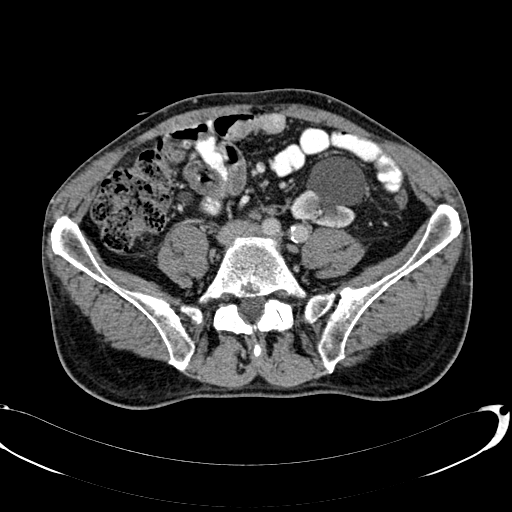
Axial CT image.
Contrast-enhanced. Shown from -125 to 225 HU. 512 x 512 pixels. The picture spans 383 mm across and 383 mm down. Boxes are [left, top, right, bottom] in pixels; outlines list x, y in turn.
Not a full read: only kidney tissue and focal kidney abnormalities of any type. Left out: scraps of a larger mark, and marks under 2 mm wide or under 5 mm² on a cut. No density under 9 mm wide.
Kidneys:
The right kidney is not seen on this cut. The left renal parenchyma is at [290, 189, 355, 229], at the level of its lower pole.
The left kidney shows no marked focal lesion here.